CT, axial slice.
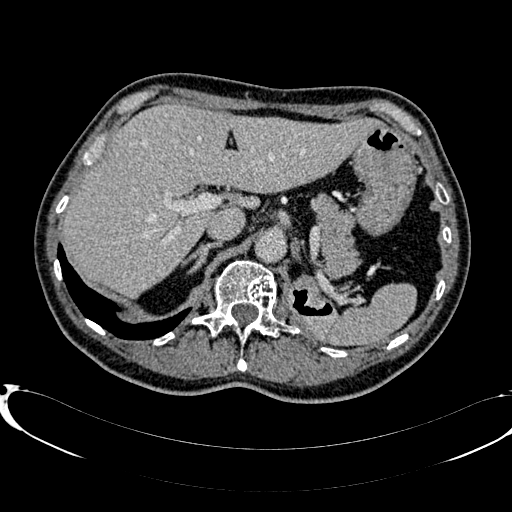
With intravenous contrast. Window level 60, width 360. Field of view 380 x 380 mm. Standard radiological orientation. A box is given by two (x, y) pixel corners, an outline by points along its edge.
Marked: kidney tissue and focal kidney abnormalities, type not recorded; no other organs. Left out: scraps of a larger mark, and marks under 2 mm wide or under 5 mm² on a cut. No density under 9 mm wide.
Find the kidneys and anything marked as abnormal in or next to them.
No kidney is on this slice, which lies roughly 3 cm above the level of the kidney.